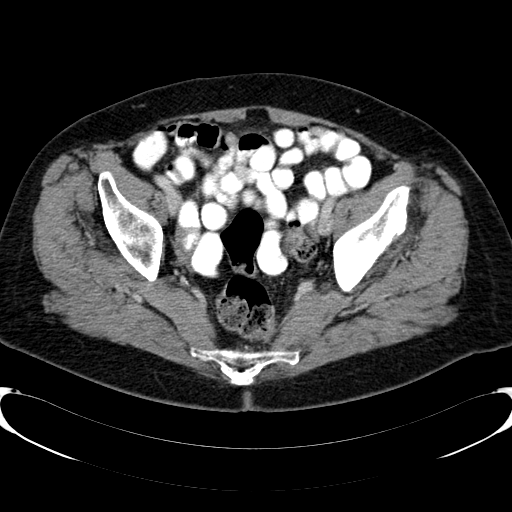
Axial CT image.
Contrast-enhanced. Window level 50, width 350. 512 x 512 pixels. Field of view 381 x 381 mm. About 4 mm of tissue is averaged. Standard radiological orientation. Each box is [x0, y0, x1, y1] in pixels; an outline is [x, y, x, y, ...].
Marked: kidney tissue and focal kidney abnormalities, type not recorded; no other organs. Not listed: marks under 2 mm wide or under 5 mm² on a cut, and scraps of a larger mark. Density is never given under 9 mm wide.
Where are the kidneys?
No kidney is on this slice, which lies about 9 cm below the level of the kidneys.
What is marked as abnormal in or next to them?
None.